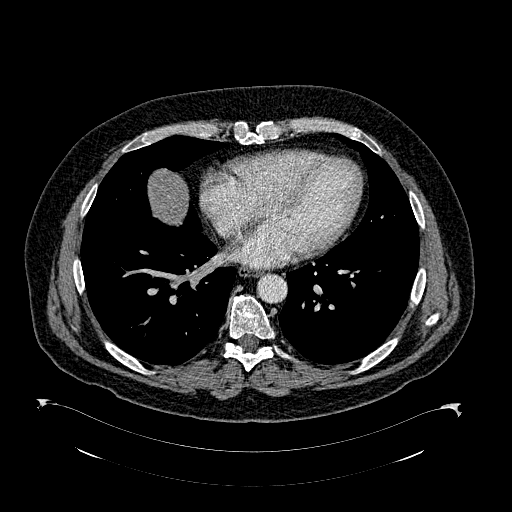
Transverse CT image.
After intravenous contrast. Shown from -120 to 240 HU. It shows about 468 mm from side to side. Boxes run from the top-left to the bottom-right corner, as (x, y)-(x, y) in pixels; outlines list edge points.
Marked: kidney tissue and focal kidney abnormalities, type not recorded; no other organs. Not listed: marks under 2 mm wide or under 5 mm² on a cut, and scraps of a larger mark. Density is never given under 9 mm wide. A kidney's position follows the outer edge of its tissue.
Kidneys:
No kidney is on this slice, which lies about 10 cm above the level of the kidneys.